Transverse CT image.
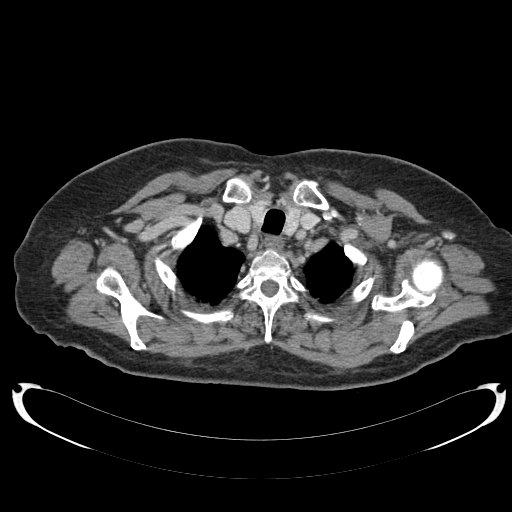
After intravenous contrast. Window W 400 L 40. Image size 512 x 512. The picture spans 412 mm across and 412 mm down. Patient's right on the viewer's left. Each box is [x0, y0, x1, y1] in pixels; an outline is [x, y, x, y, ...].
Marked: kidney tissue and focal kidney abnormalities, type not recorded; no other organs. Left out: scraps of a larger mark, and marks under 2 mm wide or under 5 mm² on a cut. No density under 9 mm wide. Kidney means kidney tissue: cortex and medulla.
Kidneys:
This slice is about 23 cm above the level of the kidneys and shows no kidney.